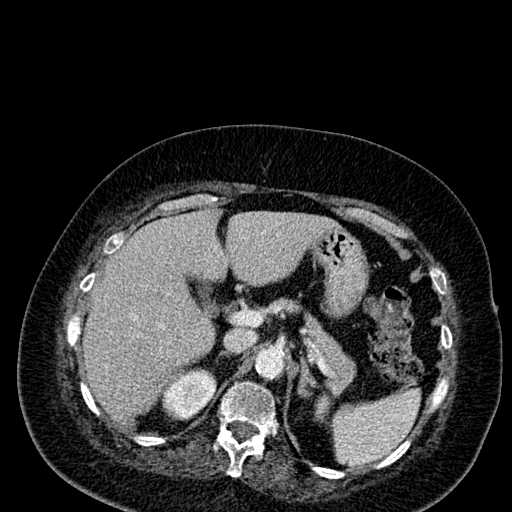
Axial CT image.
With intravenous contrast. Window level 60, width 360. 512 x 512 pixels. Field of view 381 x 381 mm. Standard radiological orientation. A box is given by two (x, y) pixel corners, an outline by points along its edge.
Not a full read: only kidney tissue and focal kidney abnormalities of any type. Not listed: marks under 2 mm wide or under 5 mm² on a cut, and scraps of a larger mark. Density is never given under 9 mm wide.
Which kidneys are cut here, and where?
The right renal parenchyma is at (163, 370)-(218, 420), cut through its upper pole. Left kidney tissue: (314, 394)-(330, 421), at the level of its upper pole.
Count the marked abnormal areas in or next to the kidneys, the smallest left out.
None.
No focal lesion is recorded in either kidney on this cut.